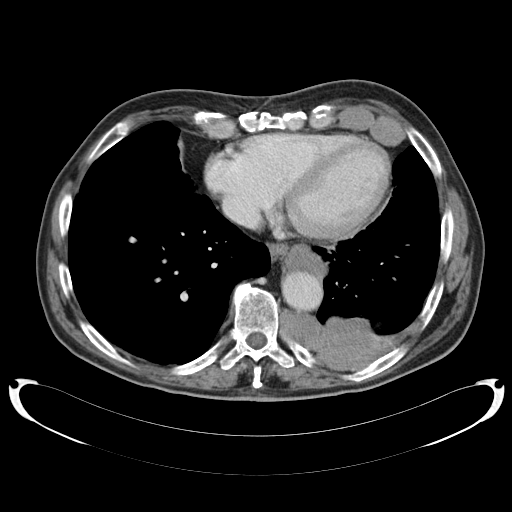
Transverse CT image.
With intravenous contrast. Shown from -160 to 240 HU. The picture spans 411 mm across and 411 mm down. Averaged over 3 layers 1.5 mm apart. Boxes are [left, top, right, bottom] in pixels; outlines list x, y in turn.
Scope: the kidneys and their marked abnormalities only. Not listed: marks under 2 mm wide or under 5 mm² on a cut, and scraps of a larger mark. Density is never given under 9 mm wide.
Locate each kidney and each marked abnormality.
No kidney is on this slice, which lies about 8 cm above the level of the kidneys.